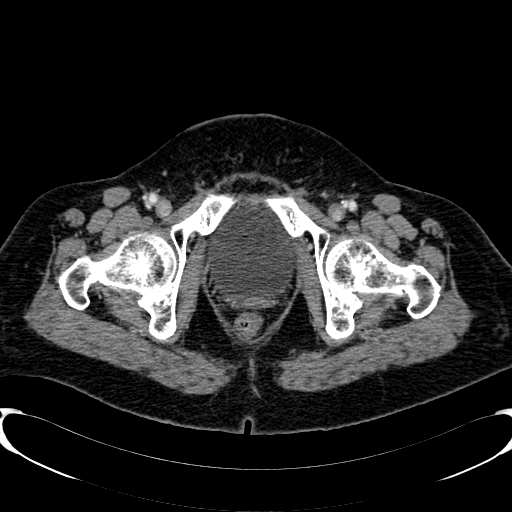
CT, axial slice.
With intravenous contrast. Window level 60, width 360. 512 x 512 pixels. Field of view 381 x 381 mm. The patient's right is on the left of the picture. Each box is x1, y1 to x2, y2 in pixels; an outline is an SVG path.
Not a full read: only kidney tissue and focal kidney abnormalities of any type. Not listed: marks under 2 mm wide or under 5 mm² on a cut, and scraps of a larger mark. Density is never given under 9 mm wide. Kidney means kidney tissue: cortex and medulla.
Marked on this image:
No kidney is on this slice, which lies about 18 cm below the level of the kidneys.